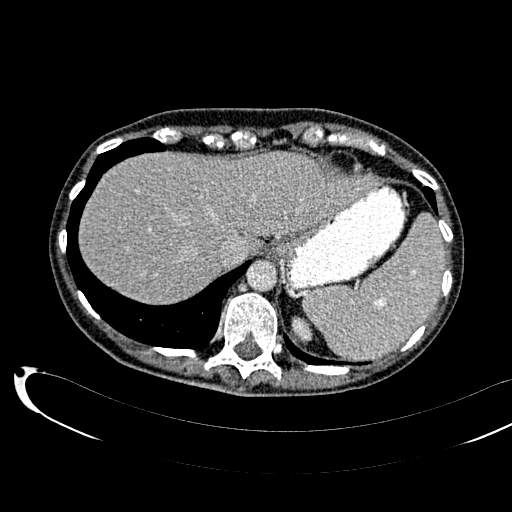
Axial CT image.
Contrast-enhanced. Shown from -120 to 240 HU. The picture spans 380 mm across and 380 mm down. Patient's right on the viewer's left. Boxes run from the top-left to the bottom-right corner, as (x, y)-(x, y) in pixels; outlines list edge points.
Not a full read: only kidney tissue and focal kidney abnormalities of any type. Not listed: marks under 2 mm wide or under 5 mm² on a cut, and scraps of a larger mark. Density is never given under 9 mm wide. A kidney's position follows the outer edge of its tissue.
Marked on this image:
The right kidney is not seen on this cut. The left renal parenchyma is at (289, 315)-(315, 344), at the level of its upper pole.
The left kidney shows no marked abnormality here.